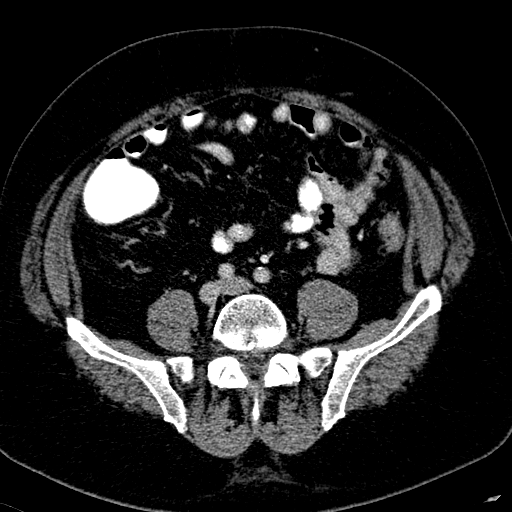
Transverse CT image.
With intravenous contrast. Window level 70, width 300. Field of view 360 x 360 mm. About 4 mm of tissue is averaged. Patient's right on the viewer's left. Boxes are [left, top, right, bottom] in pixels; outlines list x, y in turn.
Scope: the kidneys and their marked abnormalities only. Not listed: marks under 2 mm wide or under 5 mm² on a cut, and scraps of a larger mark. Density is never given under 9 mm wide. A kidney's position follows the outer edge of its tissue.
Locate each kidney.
No kidney is on this slice, which lies roughly 5 cm below the level of the kidneys.
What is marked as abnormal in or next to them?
None.